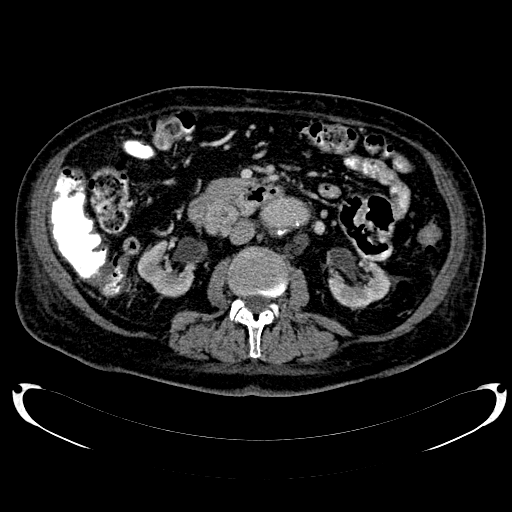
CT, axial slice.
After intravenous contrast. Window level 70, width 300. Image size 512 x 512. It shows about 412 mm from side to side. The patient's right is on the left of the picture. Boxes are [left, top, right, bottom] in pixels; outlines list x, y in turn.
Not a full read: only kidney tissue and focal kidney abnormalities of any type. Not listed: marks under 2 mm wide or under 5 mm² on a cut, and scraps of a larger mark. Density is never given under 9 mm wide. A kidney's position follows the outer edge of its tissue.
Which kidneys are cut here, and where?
Right kidney [136, 241, 196, 299]. Left kidney tissue: [326, 260, 392, 310].
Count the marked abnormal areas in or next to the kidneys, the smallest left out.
One.
- Focal lesion of the left kidney, at [363, 261, 369, 268]; seen only at its margin on this cut.
The right kidney shows no marked focal lesion here.